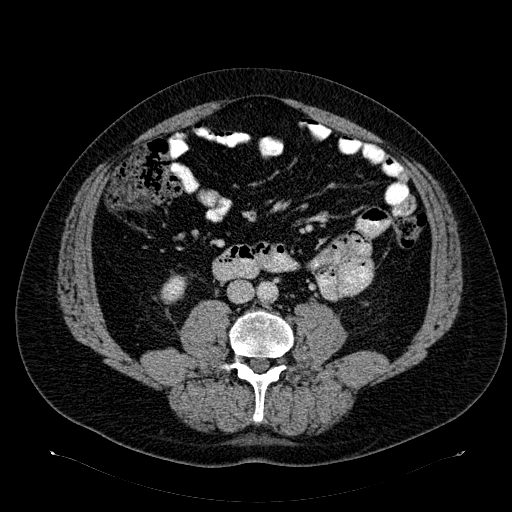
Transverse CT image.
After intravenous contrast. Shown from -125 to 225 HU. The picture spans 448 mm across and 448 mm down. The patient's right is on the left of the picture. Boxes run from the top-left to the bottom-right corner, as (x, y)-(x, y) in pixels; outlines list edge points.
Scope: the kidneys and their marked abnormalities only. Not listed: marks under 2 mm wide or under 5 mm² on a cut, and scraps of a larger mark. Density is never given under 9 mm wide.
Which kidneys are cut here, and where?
The right renal parenchyma is at (160, 273)-(187, 304), cut through its lower pole. No left kidney on this image.
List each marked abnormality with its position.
None to list on this cut.